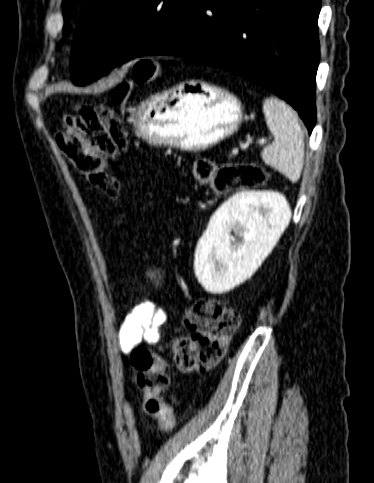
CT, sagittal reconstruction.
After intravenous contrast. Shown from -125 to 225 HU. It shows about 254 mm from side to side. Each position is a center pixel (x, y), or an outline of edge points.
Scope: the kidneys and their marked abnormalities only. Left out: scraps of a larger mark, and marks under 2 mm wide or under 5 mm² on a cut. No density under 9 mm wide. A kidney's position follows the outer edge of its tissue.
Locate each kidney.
Left kidney tissue: outline (245, 190) (269, 190) (271, 192) (278, 192) (282, 194) (287, 199) (289, 206) (291, 208) (289, 223) (273, 249) (260, 264) (256, 271) (244, 282) (235, 287) (234, 289) (231, 289) (221, 294) (214, 293) (212, 291) (207, 291) (202, 287) (195, 273) (195, 252) (198, 246) (197, 244) (204, 232) (208, 228) (209, 223) (219, 205) (234, 194) (238, 194).
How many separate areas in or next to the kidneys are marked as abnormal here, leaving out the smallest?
None.
The left kidney shows no marked abnormality here.